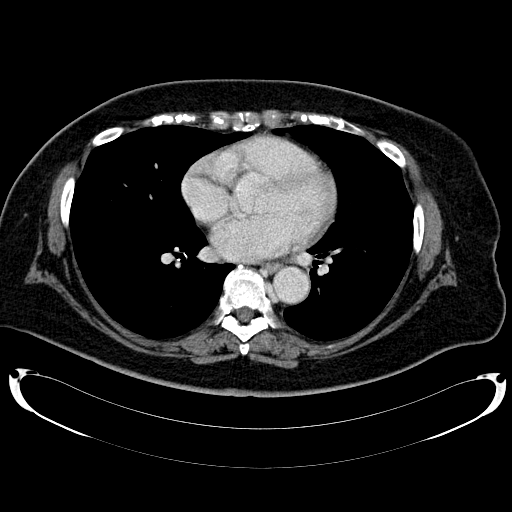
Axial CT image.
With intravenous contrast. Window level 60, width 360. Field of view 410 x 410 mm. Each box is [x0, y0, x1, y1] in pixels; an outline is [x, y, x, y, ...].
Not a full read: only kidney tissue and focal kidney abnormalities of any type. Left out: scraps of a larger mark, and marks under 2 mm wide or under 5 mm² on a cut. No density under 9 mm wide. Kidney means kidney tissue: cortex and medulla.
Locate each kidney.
This slice is about 16 cm above the level of the kidney and shows no kidney.
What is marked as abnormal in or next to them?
None.